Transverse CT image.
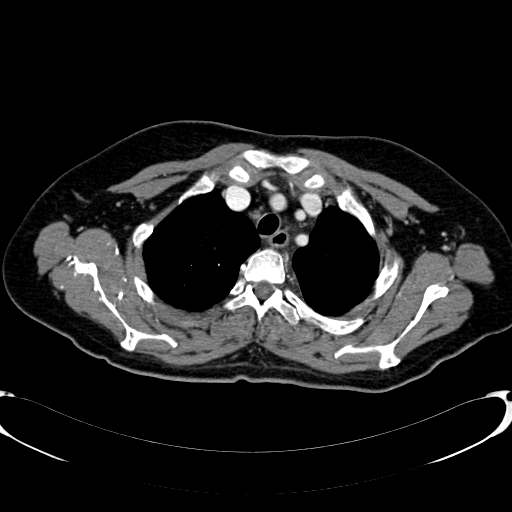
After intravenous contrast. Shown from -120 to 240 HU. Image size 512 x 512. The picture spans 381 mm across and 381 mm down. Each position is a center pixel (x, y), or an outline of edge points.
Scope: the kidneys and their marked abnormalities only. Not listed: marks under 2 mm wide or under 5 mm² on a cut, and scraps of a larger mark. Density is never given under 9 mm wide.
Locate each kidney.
The slice lies above the level of the kidneys, by roughly 18 cm; no kidney tissue is cut.
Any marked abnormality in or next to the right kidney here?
No.
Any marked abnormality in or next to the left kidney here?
No.